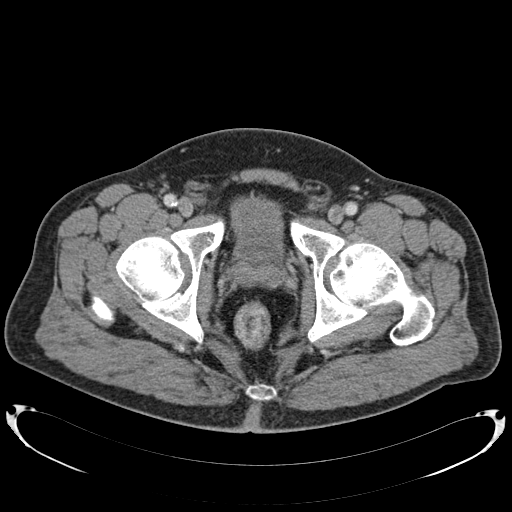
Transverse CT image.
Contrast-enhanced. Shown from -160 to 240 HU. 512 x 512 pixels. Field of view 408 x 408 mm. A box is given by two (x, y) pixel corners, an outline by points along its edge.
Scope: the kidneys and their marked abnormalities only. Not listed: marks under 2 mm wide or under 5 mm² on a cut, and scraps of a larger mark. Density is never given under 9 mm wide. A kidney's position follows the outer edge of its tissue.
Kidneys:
No kidney is on this slice, which lies roughly 15 cm below the level of the kidneys.